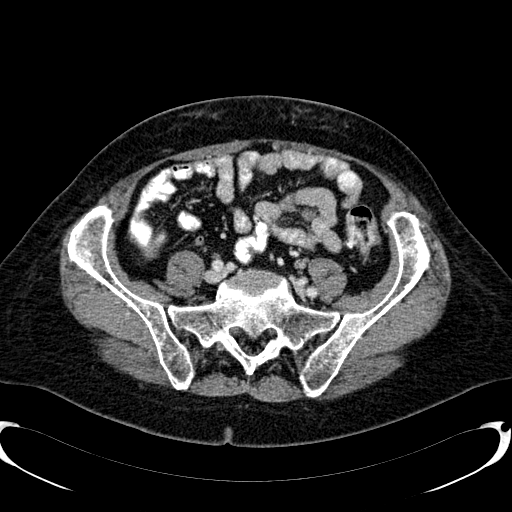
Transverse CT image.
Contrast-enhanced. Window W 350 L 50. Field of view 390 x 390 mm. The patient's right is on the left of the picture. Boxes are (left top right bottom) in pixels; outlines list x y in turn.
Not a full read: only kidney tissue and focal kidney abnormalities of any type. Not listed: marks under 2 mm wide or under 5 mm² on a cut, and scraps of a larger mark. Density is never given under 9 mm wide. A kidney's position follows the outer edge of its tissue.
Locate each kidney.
This slice is about 6 cm below the level of the kidney and shows no kidney.
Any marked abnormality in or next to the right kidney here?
No.
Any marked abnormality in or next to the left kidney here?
No.